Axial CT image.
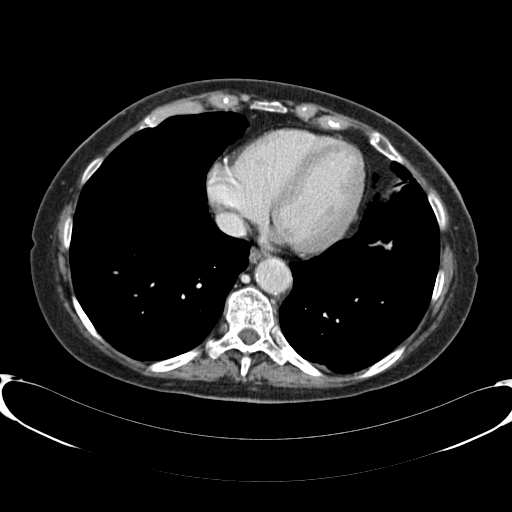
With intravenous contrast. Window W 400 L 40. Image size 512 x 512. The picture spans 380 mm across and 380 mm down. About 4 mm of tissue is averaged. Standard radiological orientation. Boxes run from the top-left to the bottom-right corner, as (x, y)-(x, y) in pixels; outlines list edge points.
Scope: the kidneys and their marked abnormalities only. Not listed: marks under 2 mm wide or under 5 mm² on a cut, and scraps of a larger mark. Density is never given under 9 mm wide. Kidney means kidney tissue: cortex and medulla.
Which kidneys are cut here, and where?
The slice lies above the level of the kidney, by about 11 cm; no kidney tissue is cut.
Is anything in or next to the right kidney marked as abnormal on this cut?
No.
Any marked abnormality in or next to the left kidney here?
No.